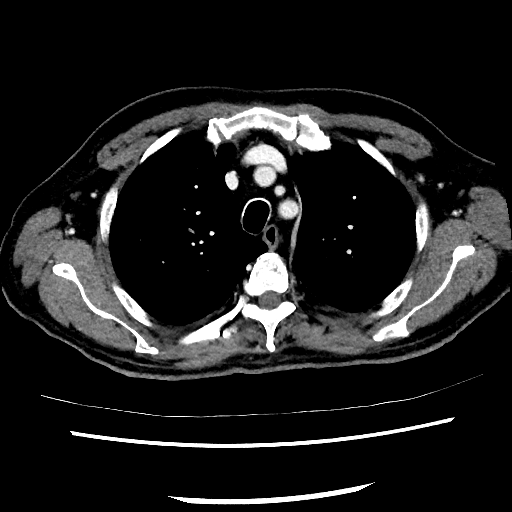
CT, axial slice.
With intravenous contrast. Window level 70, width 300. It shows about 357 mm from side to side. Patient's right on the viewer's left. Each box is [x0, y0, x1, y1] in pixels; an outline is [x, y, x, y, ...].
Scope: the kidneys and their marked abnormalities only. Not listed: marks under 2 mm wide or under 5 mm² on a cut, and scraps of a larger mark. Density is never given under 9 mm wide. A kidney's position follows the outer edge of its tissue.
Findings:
The slice lies above the level of the kidneys, by about 20 cm; no kidney tissue is cut.